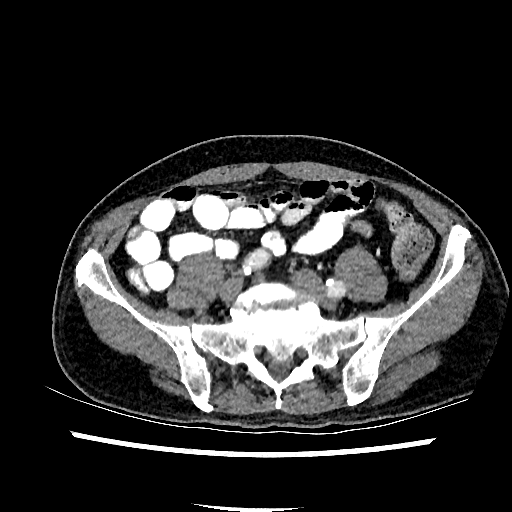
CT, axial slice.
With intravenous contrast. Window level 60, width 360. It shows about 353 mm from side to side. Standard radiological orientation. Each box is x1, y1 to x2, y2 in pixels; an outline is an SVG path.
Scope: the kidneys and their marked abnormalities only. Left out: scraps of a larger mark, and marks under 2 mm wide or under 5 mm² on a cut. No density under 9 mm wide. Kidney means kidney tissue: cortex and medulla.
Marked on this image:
The slice lies below the level of the kidneys, by about 8 cm; no kidney tissue is cut.